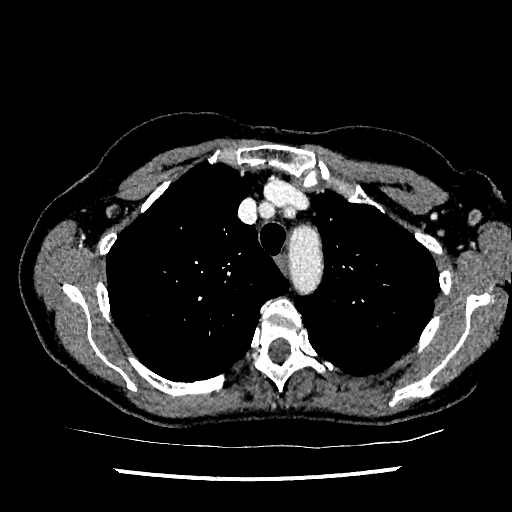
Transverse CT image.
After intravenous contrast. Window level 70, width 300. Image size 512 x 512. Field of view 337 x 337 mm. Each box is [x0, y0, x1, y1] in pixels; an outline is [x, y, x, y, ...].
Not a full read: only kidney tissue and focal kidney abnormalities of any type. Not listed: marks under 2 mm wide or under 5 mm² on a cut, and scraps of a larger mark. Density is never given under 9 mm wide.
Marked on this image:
This slice is roughly 21 cm above the level of the kidneys and shows no kidney.